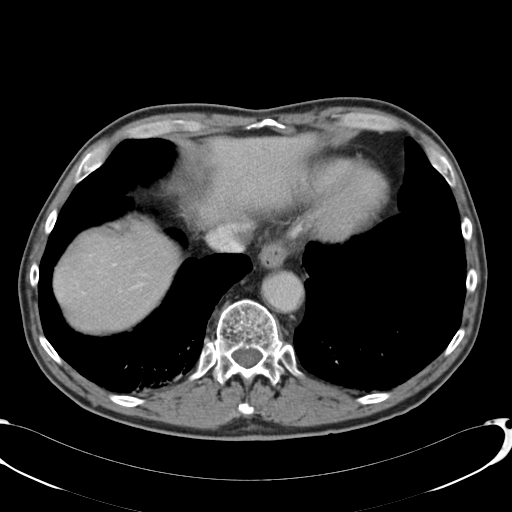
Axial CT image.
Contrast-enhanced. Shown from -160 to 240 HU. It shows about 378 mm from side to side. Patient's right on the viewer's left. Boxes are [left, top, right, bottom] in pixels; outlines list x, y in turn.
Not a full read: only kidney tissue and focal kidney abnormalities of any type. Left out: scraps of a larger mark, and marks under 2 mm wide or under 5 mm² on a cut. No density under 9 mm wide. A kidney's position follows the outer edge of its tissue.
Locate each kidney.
The slice lies above the level of the kidneys, by about 5 cm; no kidney tissue is cut.
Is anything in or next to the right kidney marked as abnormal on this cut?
No.
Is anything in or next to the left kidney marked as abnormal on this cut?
No.